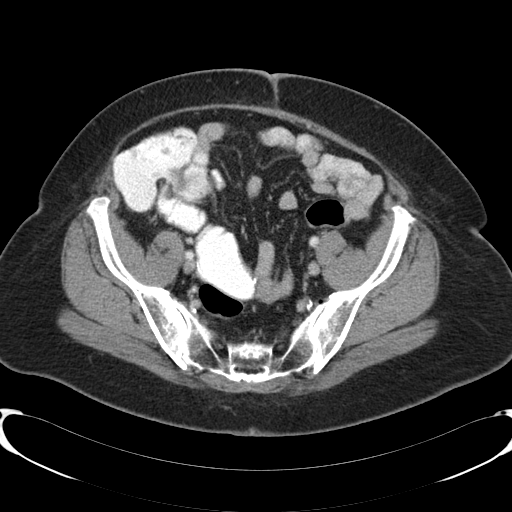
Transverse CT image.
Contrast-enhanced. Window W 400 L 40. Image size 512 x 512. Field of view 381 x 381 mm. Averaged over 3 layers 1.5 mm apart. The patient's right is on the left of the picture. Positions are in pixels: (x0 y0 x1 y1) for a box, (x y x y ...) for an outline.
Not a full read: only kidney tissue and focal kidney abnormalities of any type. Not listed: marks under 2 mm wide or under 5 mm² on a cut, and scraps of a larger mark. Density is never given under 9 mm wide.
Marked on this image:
No kidney is on this slice, which lies about 9 cm below the level of the kidneys.